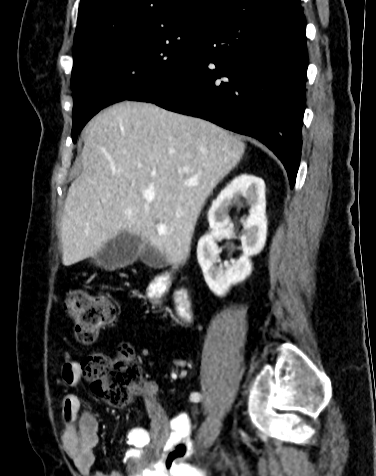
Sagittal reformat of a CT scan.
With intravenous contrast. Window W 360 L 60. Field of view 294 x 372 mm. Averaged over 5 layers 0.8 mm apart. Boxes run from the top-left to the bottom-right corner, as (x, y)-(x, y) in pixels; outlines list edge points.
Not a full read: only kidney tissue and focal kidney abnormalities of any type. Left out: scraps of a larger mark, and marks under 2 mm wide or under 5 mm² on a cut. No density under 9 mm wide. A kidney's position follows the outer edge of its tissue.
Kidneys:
The right renal parenchyma is at (195, 172)-(269, 298).
No focal abnormality is marked in the right kidney on this image.